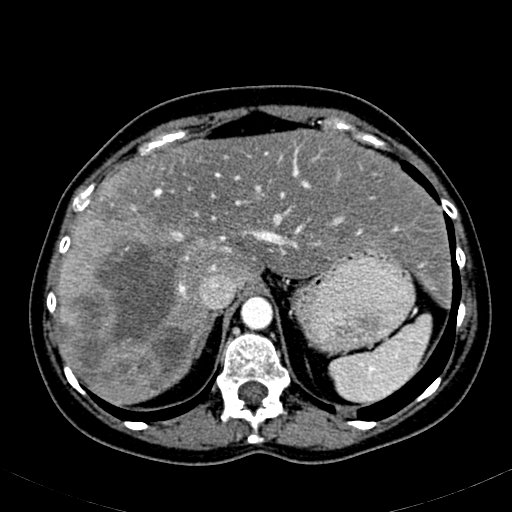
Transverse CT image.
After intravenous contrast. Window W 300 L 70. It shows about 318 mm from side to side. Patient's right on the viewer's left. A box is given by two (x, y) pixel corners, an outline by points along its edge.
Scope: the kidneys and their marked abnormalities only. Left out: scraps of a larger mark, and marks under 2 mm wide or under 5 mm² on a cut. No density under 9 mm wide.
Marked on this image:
This slice is less than 3 cm above the level of the kidneys and shows no kidney.